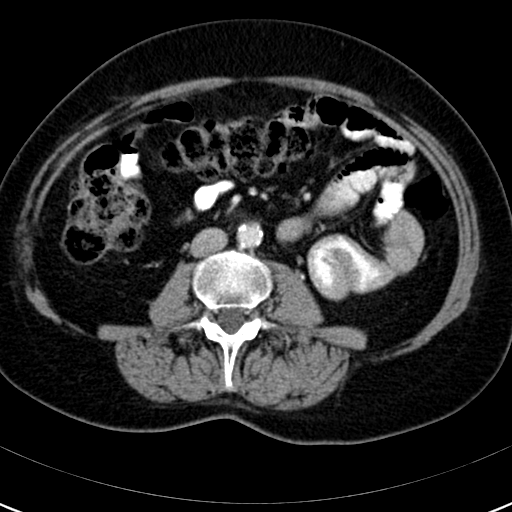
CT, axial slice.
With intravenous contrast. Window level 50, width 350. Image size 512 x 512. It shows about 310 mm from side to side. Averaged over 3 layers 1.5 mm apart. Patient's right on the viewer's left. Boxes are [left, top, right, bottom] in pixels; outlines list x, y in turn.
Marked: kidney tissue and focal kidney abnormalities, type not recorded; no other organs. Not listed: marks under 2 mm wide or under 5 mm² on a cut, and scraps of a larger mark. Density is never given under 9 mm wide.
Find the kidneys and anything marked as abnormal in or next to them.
The slice lies below the level of the kidneys, by less than 3 cm; no kidney tissue is cut.